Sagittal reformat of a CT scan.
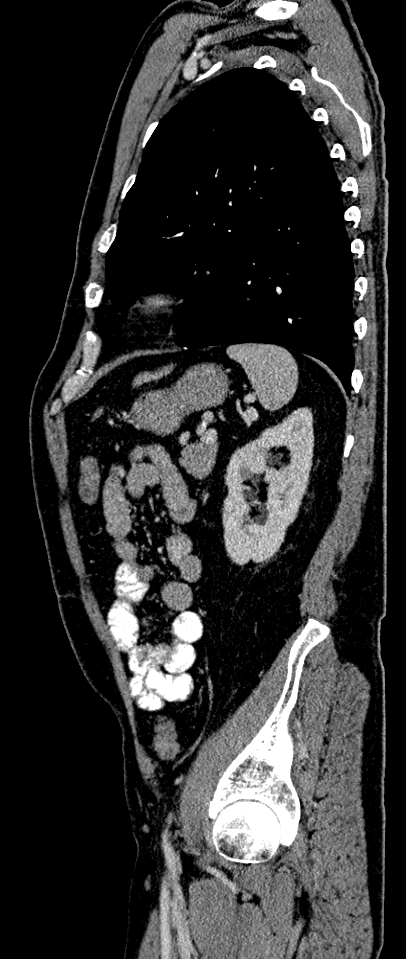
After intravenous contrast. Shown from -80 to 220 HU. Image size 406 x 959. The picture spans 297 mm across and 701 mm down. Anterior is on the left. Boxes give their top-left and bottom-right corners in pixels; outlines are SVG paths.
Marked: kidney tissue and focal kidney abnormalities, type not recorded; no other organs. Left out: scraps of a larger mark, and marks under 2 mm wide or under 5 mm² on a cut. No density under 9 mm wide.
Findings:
Left kidney tissue: x1=221 y1=406 x2=315 y2=567.
- Area marked in the left renal sinus, at x1=243 y1=489 x2=258 y2=498; as with every area marked in the sinus, lesion and collecting system are not told apart.
- Area marked in the left renal sinus, at x1=257 y1=502 x2=268 y2=517.